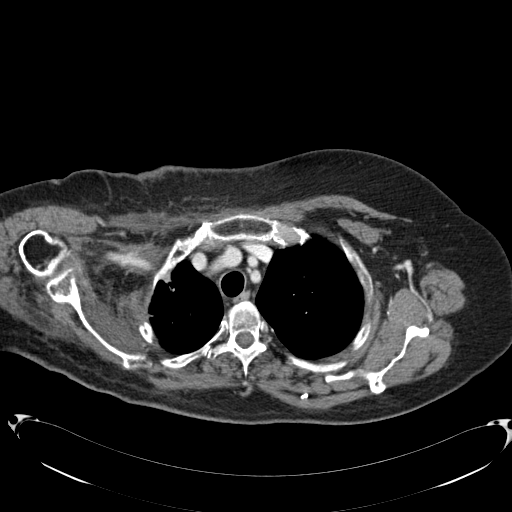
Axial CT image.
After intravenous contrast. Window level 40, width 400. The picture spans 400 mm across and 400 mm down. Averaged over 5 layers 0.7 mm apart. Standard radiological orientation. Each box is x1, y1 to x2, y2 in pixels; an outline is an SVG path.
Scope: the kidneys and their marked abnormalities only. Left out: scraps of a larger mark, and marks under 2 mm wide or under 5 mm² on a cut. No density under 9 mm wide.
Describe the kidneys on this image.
The slice lies above the level of the kidneys, by roughly 22 cm; no kidney tissue is cut.